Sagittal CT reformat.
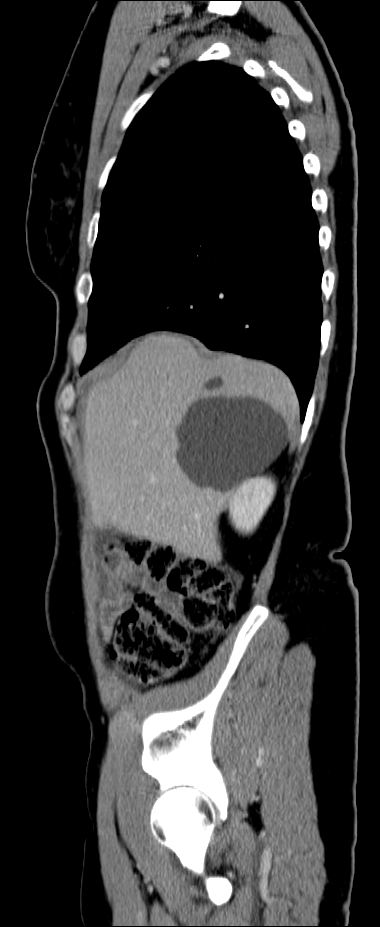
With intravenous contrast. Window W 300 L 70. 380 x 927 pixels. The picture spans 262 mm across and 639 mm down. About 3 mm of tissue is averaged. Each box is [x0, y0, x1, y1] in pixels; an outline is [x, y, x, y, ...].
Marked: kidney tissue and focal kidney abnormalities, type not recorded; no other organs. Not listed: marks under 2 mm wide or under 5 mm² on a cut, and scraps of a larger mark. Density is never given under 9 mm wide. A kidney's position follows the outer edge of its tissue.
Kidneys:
Right kidney tissue: [228, 475, 276, 536].
No focal abnormality is marked in the right kidney on this image.